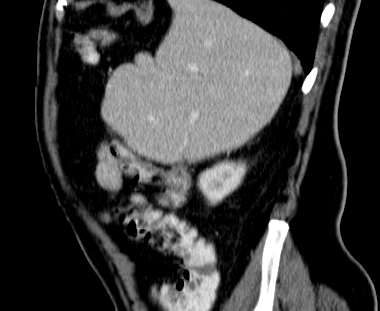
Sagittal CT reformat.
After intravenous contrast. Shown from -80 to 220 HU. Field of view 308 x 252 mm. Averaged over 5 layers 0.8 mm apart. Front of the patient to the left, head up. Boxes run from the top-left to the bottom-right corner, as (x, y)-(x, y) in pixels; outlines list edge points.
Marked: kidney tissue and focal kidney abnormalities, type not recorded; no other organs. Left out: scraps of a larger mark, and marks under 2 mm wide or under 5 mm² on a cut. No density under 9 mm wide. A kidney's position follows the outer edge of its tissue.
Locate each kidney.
The left renal parenchyma is at (196, 158)-(249, 208).
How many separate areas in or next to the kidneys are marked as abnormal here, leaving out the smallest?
None to list on this cut.